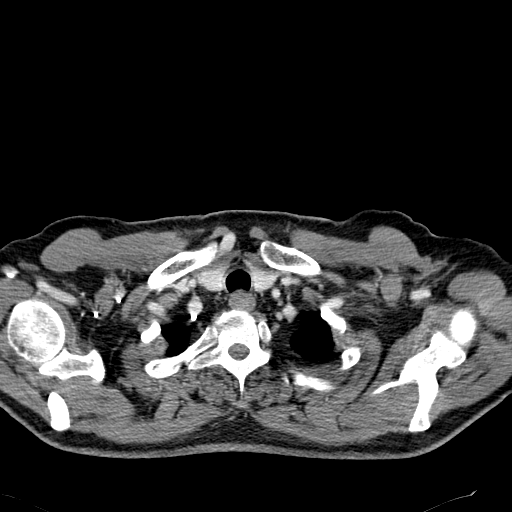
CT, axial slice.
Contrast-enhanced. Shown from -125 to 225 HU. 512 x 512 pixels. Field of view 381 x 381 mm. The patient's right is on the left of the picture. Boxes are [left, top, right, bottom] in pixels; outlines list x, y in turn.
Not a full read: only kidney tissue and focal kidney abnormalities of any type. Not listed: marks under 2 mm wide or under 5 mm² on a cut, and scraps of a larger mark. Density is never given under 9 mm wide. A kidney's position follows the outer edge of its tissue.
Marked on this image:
This slice is roughly 25 cm above the level of the kidneys and shows no kidney.